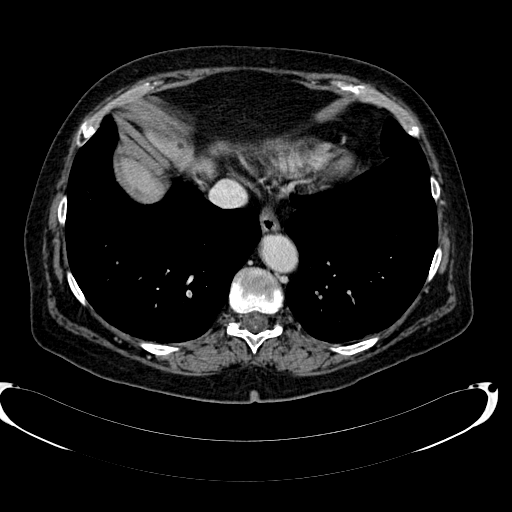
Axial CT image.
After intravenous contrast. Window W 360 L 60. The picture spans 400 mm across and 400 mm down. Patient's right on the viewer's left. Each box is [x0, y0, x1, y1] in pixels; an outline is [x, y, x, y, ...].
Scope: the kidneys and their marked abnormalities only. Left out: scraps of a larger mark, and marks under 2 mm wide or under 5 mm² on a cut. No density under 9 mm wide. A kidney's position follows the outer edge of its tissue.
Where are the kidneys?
The slice lies above the level of the kidneys, by about 6 cm; no kidney tissue is cut.
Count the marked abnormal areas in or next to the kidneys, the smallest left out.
None.